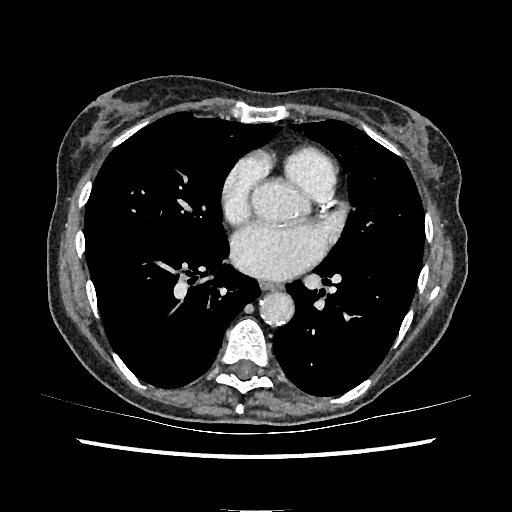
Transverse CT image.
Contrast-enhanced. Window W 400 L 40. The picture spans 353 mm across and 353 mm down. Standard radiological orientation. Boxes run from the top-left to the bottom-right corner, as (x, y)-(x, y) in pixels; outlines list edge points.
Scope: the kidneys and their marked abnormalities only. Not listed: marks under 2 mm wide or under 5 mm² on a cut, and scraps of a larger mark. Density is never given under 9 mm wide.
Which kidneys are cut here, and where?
This slice is about 11 cm above the level of the kidneys and shows no kidney.
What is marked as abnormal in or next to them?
None.